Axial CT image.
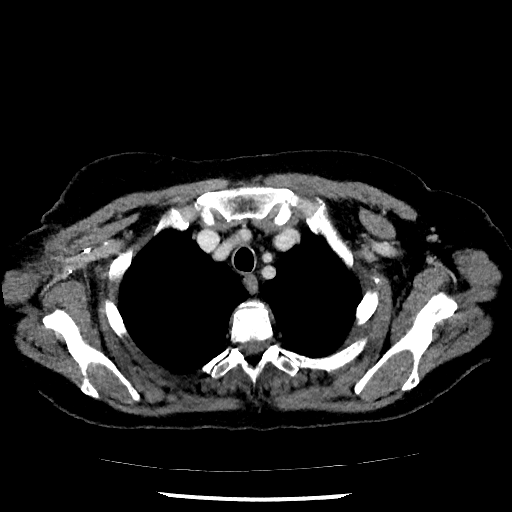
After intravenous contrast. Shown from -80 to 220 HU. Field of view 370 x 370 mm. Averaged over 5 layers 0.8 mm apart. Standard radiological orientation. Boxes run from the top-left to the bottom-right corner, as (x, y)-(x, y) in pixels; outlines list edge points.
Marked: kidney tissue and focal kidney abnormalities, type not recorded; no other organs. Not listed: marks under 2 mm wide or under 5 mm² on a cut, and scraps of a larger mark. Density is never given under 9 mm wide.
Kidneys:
This slice is roughly 24 cm above the level of the kidneys and shows no kidney.